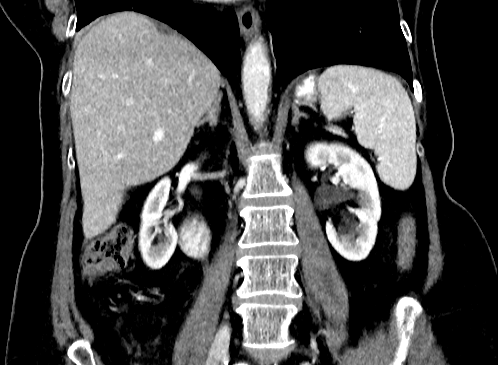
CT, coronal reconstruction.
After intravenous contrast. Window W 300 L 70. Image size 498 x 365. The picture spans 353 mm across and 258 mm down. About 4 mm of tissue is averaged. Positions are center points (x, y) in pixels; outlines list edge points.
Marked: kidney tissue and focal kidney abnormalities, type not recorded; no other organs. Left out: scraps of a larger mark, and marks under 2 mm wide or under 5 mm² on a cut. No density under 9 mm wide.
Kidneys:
Right kidney tissue: outline (163, 178) (169, 179) (171, 186) (167, 195) (167, 202) (164, 211) (157, 227) (157, 237) (154, 239) (153, 242) (155, 244) (160, 240) (161, 237) (165, 236) (165, 225) (171, 225) (174, 229) (176, 233) (177, 243) (169, 259) (161, 267) (153, 268) (145, 262) (141, 249) (139, 247) (139, 241) (141, 238) (140, 228) (142, 225) (141, 214) (144, 210) (144, 207) (148, 201) (150, 194) (158, 182). Left kidney tissue: outline (329, 143) (352, 149) (369, 165) (374, 179) (377, 183) (381, 210) (377, 225) (377, 233) (371, 248) (363, 260) (352, 261) (345, 258) (333, 246) (326, 234) (326, 223) (329, 222) (332, 225) (336, 226) (339, 231) (358, 236) (360, 230) (359, 210) (361, 207) (360, 197) (357, 189) (345, 180) (344, 176) (339, 173) (339, 168) (335, 164) (329, 164) (326, 166) (313, 166) (312, 163) (306, 157) (314, 145).
No focal abnormality is marked in either kidney on this image.